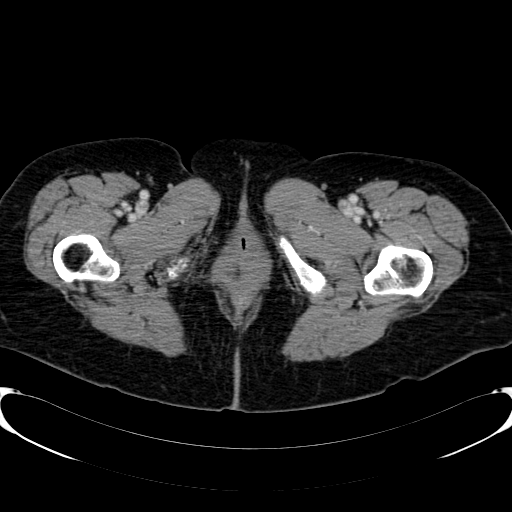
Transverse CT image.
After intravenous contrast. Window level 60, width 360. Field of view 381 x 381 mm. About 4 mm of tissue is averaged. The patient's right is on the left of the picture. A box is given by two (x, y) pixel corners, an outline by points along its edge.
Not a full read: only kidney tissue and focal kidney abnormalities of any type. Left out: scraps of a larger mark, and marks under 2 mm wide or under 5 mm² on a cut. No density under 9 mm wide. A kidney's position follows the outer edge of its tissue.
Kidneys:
This slice is about 20 cm below the level of the kidneys and shows no kidney.